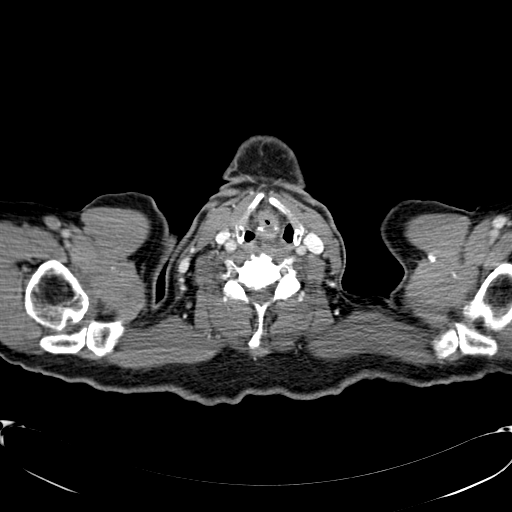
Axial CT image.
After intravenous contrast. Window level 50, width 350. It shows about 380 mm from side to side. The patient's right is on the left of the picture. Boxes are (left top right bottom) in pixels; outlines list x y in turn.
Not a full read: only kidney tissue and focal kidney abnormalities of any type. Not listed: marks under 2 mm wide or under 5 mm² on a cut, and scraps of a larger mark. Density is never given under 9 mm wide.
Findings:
No kidney is on this slice, which lies roughly 30 cm above the level of the kidney.